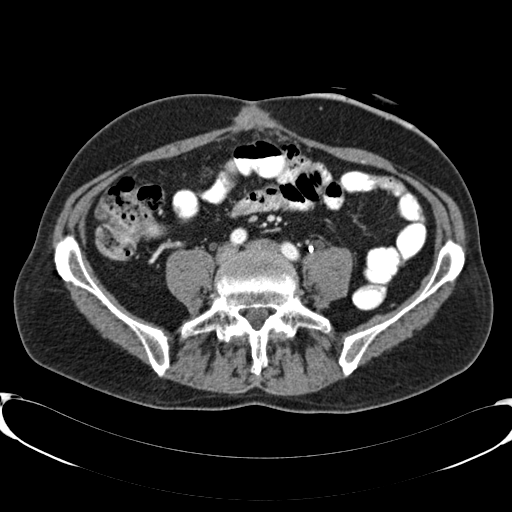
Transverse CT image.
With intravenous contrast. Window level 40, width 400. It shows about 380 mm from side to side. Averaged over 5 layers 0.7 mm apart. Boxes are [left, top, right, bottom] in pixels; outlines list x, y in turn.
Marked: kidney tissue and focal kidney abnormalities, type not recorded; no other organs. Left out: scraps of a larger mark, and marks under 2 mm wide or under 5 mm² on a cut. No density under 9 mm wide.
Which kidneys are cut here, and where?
This slice is roughly 6 cm below the level of the kidneys and shows no kidney.
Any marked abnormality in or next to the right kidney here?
No.
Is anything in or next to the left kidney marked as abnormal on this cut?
No.